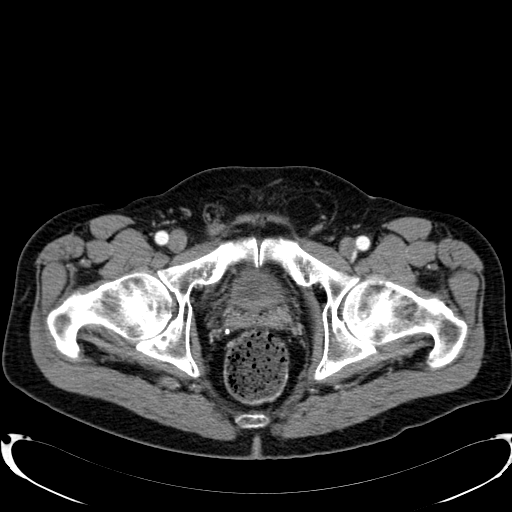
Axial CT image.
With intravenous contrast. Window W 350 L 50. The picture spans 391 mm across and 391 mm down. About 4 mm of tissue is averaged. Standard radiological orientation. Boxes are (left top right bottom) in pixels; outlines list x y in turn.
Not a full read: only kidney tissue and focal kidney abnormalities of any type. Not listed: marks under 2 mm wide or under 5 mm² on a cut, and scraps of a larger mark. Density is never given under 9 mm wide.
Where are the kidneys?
No kidney is on this slice, which lies about 17 cm below the level of the kidney.
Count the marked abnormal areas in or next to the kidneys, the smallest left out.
None.